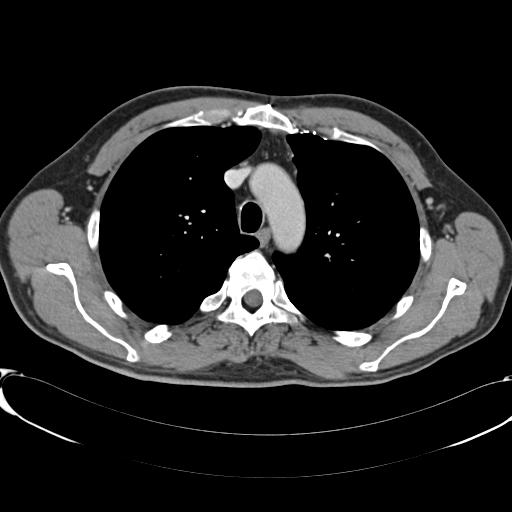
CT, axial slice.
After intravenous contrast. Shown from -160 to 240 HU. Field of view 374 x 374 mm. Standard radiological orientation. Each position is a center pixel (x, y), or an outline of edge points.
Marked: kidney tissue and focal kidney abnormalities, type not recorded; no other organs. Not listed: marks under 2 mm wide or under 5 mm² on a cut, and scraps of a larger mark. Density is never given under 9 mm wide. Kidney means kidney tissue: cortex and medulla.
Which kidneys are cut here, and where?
The slice lies above the level of the kidneys, by roughly 19 cm; no kidney tissue is cut.
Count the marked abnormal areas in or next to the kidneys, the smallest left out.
None.